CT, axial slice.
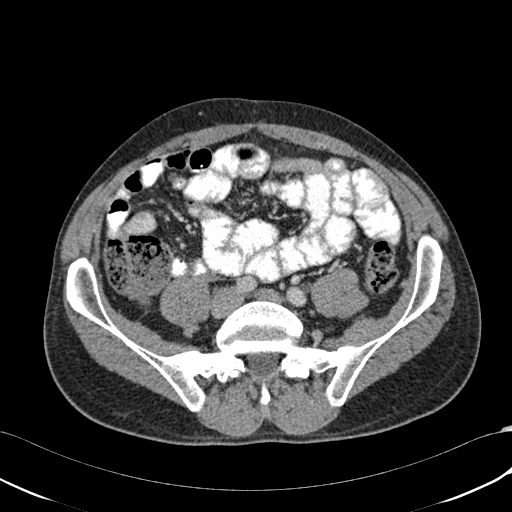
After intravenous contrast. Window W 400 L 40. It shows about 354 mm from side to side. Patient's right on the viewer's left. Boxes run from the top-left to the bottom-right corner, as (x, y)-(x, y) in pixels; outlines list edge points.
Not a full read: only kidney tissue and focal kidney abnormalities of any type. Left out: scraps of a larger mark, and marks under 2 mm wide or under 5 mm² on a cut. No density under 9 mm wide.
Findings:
No kidney is on this slice, which lies about 5 cm below the level of the kidneys.